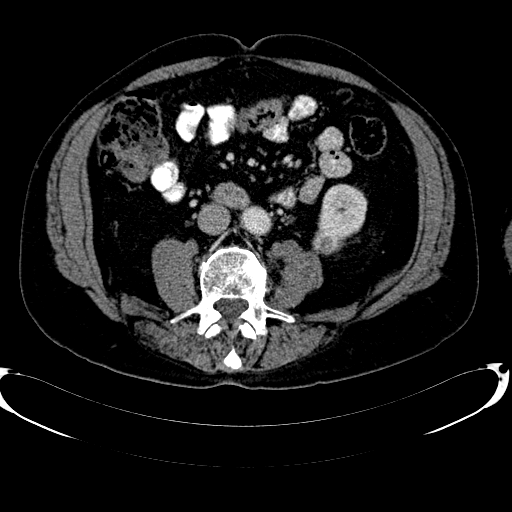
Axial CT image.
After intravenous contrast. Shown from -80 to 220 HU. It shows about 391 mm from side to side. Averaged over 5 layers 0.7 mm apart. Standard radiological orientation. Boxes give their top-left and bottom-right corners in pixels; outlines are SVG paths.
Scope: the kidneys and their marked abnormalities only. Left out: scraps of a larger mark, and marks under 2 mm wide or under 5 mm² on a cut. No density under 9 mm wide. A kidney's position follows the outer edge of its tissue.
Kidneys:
The right kidney is not seen on this cut. Left kidney tissue: outline M338 184H346L355 187L364 195L365 199L367 200V212L365 213L363 225L357 232L352 234L351 236L344 238L341 242L337 241L336 237L333 234L327 231L320 232L323 196L325 195L327 190Z; the slice crosses its lower third.
[{"finding": "abnormality", "kidney": "left", "site": "posteromedial part", "size": "20 mm", "density": "about 80 HU inside, darker than the nearby kidney tissue (about 130 HU)", "location": "x1=311 y1=230 x2=338 y2=256"}]